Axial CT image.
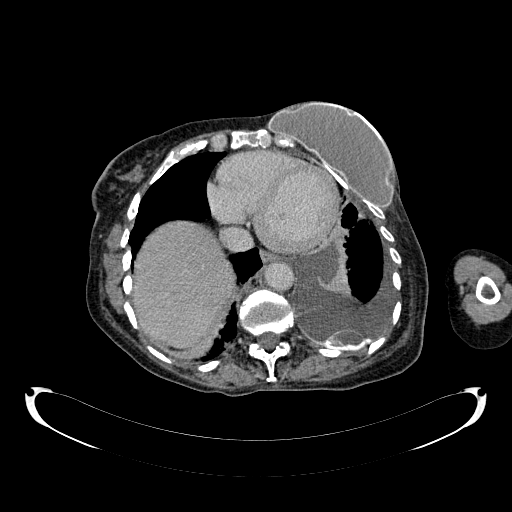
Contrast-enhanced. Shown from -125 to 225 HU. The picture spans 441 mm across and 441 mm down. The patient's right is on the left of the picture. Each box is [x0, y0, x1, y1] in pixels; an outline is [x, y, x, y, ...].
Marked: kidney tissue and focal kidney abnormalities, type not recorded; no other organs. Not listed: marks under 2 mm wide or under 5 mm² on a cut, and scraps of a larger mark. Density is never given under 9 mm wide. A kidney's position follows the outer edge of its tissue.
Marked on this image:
This slice is roughly 3 cm above the level of the kidneys and shows no kidney.